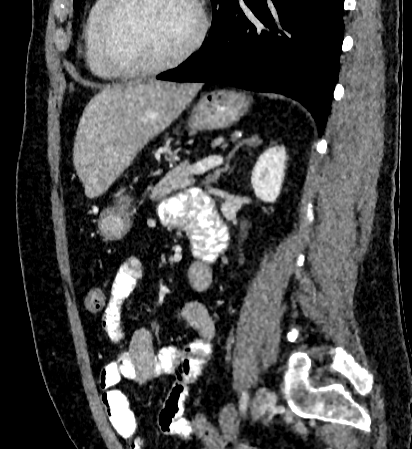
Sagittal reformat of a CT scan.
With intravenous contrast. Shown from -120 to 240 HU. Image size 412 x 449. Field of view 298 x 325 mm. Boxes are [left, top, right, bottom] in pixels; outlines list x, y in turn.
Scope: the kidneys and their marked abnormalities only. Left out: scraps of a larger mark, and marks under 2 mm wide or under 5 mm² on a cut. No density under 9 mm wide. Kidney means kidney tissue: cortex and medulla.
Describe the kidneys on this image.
Left kidney tissue: [249, 144, 288, 203].
The left kidney shows no marked focal lesion here.